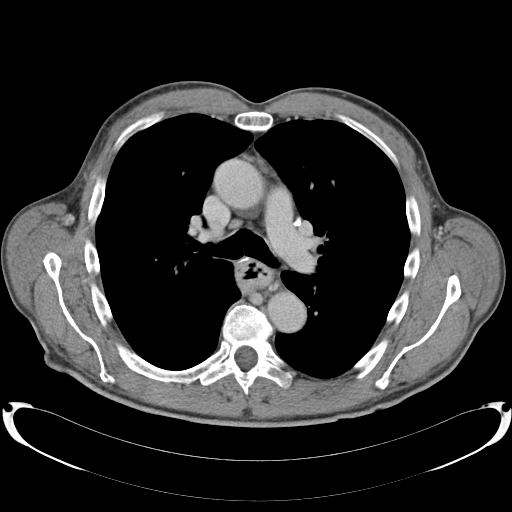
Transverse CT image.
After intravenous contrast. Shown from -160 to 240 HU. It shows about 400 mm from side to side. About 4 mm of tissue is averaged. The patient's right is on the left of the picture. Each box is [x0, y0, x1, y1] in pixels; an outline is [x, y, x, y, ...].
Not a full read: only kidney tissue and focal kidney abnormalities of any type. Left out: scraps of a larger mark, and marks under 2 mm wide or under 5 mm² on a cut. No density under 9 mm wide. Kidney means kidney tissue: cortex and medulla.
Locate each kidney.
No kidney is on this slice, which lies about 11 cm above the level of the kidneys.
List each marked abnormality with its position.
None.